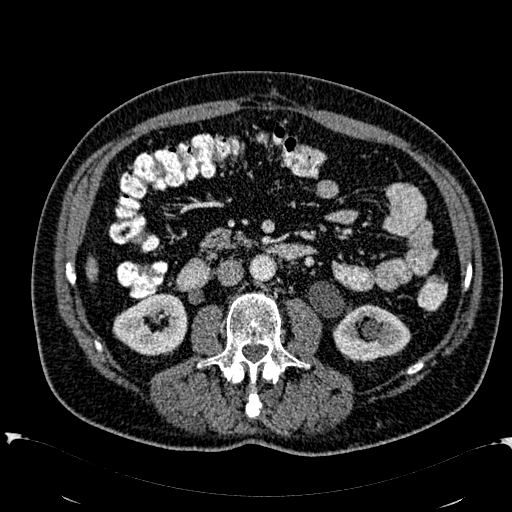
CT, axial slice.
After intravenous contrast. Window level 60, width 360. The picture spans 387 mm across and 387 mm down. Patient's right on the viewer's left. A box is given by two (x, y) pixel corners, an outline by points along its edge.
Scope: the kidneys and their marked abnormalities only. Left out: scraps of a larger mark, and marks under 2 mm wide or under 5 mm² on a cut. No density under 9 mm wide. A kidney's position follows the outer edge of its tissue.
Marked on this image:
Right kidney tissue: outline (158, 293) (174, 295) (183, 304) (186, 312) (187, 332) (182, 342) (174, 350) (165, 354) (144, 355) (138, 353) (132, 349) (126, 342) (116, 337) (113, 332) (113, 323) (118, 316) (128, 309); the slice crosses its lower pole. Left kidney tissue: outline (363, 306) (380, 307) (383, 310) (389, 311) (391, 314) (400, 319) (410, 332) (410, 340) (405, 348) (393, 355) (380, 357) (374, 360) (356, 360) (344, 355) (338, 349) (334, 341) (334, 332) (336, 328) (352, 311); the slice crosses its lower pole.
No focal abnormality is marked in either kidney on this image.